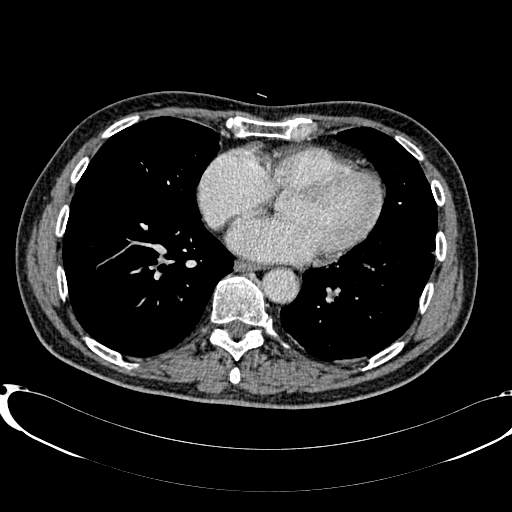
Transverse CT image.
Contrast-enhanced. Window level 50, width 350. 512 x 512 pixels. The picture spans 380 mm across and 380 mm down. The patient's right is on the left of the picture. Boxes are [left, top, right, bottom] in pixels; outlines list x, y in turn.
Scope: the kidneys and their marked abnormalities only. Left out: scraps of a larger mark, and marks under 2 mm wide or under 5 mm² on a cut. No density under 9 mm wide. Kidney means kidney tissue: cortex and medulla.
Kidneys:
No kidney is on this slice, which lies about 14 cm above the level of the kidney.